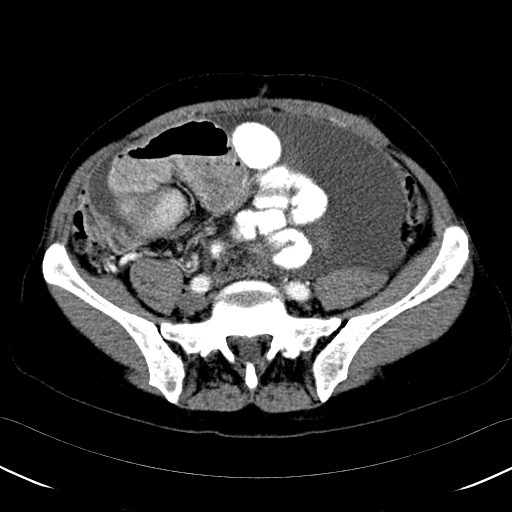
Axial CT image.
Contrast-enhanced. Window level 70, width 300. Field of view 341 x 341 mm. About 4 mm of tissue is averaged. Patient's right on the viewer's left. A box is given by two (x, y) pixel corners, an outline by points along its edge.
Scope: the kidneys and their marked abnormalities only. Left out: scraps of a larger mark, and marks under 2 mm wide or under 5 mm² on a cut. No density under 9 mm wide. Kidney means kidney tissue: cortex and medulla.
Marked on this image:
The slice lies below the level of the kidneys, by about 8 cm; no kidney tissue is cut.